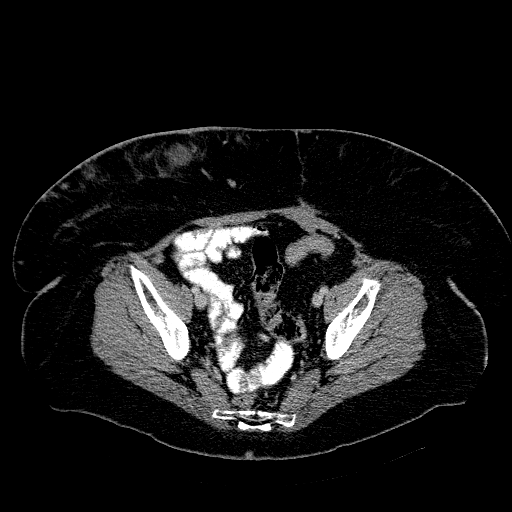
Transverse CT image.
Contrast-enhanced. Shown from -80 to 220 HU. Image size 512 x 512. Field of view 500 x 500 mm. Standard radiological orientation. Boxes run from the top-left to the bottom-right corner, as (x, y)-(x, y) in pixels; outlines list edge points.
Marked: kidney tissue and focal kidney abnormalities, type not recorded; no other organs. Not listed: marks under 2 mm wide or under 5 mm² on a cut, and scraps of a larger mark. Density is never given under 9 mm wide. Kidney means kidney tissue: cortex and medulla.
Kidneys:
No kidney is on this slice, which lies roughly 15 cm below the level of the kidneys.